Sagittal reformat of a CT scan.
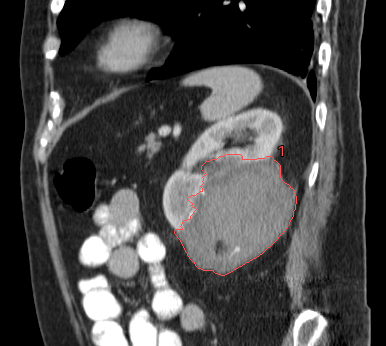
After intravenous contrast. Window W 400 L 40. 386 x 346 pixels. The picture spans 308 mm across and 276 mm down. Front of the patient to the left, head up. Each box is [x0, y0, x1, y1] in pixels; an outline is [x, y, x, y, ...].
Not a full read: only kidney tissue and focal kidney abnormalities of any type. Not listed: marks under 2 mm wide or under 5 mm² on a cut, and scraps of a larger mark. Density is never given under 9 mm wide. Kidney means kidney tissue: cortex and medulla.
Left kidney tissue: outline [258, 108, 276, 112, 283, 123, 280, 140, 276, 146, 273, 156, 265, 160, 257, 161, 242, 161, 240, 156, 227, 156, 224, 158, 220, 158, 217, 161, 212, 161, 213, 159, 210, 158, 209, 159, 211, 162, 206, 163, 204, 165, 198, 163, 195, 166, 197, 168, 202, 167, 208, 175, 204, 178, 205, 184, 202, 186, 204, 188, 204, 193, 201, 193, 196, 197, 192, 197, 189, 199, 194, 203, 193, 205, 198, 209, 190, 221, 184, 223, 182, 226, 184, 228, 183, 231, 174, 231, 167, 219, 163, 206, 164, 187, 170, 177, 182, 166, 184, 158, 194, 142, 206, 131, 209, 126, 212, 126, 217, 122, 224, 121, 236, 114].
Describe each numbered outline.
1. The left kidney has a lesion of 104 by 82 mm, average density 55 HU, hypodense to the adjacent parenchyma (100 HU).